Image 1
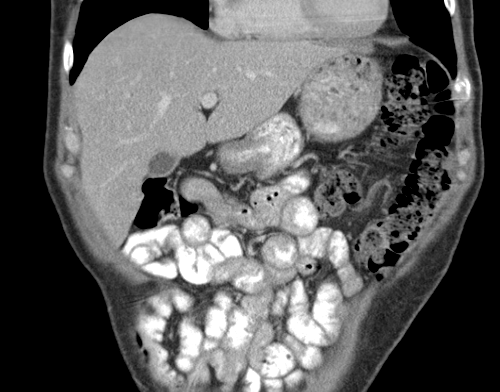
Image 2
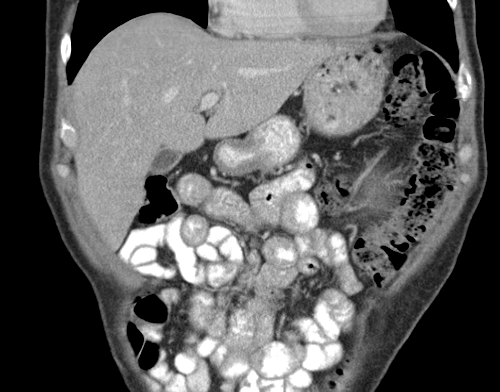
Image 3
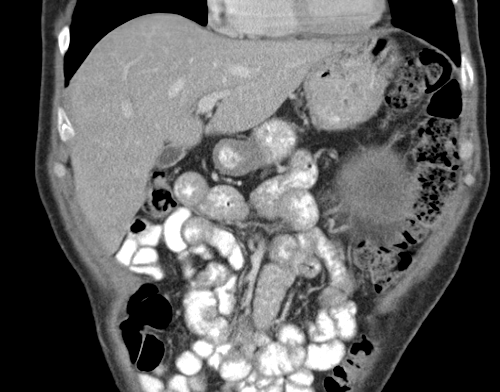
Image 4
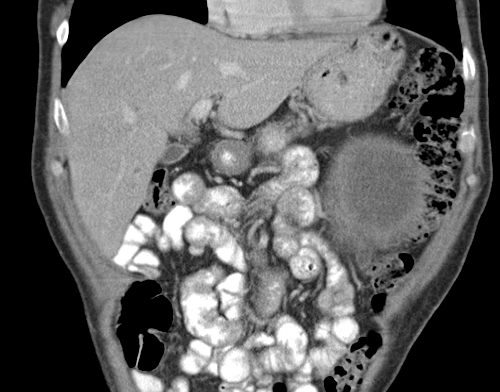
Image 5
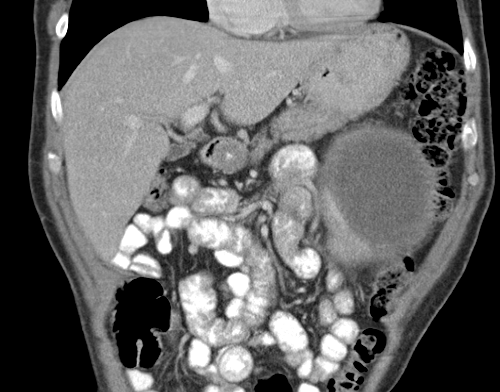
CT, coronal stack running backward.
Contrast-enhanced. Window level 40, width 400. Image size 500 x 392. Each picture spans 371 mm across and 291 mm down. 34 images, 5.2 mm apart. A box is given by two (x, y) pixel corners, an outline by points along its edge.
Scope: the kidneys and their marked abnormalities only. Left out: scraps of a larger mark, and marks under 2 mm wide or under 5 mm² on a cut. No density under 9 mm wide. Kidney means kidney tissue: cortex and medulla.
Left kidney: first seen on image 3. The left kidney shows a focal lesion that goes on past image 5.
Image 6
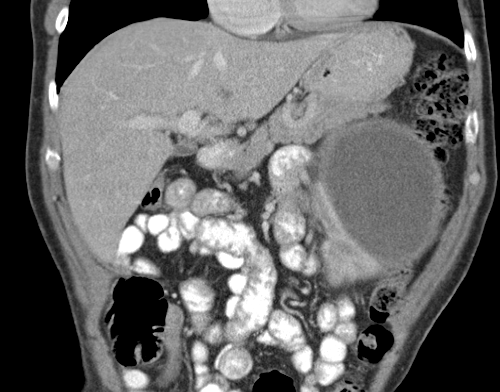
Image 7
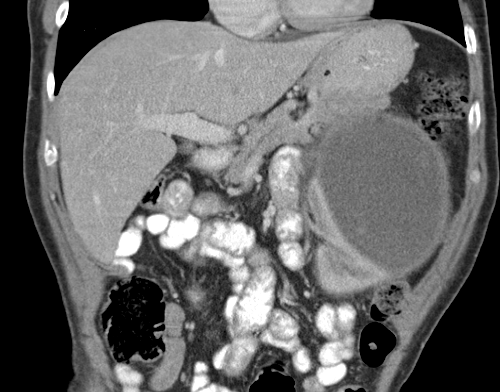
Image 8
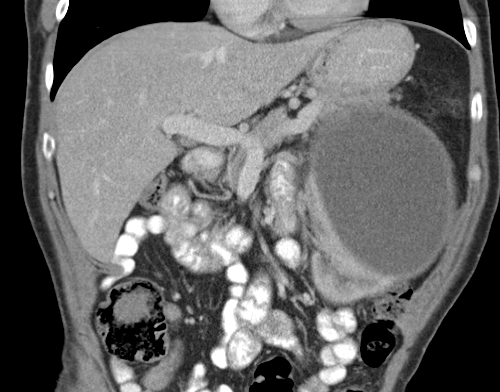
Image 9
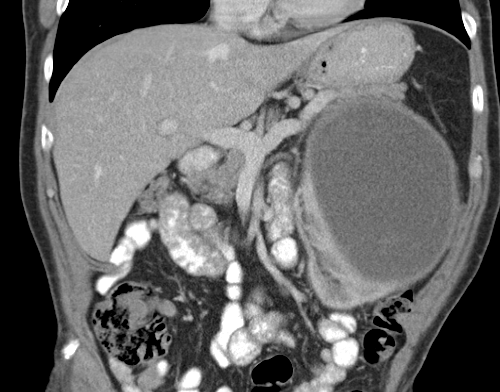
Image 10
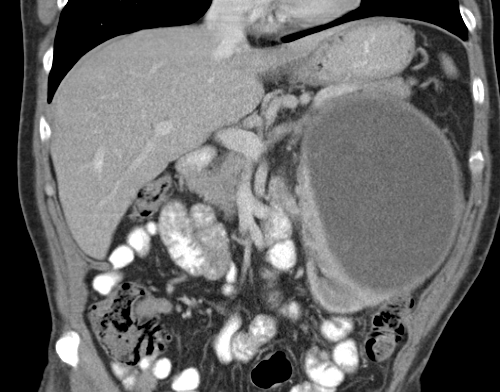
On image 7, left kidney outline (311, 156) (314, 157) (317, 167) (317, 186) (319, 194) (327, 205) (332, 219) (338, 226) (342, 238) (353, 247) (363, 258) (378, 266) (379, 269) (382, 271) (393, 272) (394, 274) (392, 276) (377, 282) (364, 285) (353, 291) (346, 293) (330, 293) (324, 288) (317, 261) (316, 221) (307, 201) (309, 191) (309, 183) (307, 176). A focal lesion on the left continues beyond image 10.
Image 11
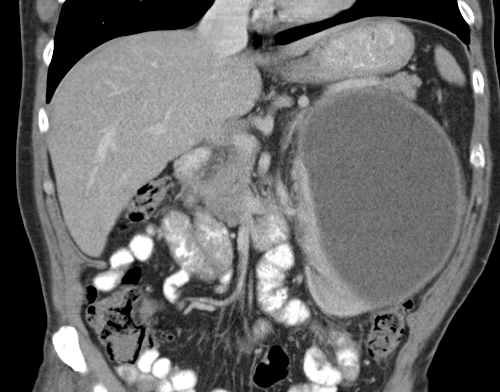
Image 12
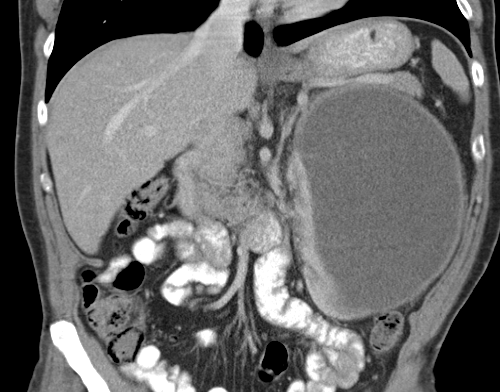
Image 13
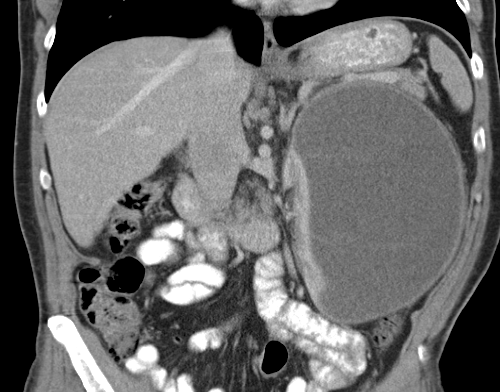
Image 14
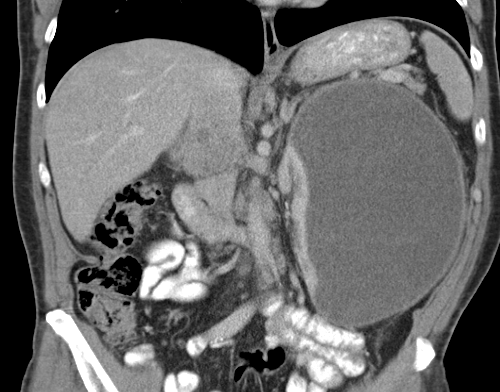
Image 14: left kidney outline (292, 142) (306, 168) (306, 201) (304, 217) (307, 242) (306, 257) (307, 260) (315, 266) (315, 283) (314, 291) (311, 294) (294, 244) (293, 221) (289, 212) (289, 199) (285, 197) (281, 191) (279, 181) (279, 168) (282, 163) (283, 156). The left kidney shows a focal lesion that goes on past image 14.
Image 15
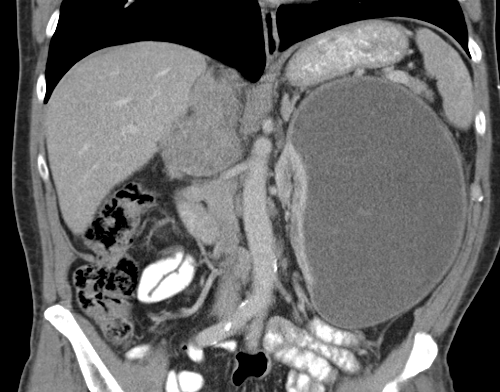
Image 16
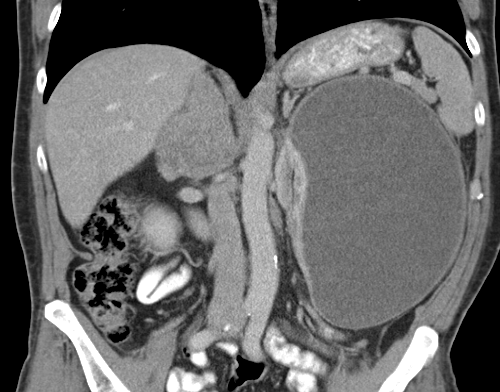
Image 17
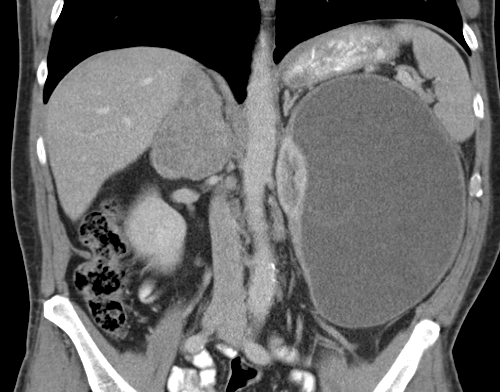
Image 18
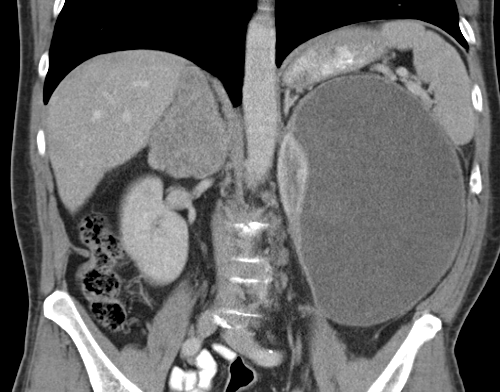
Right kidney: first seen on image 16. On image 18, right kidney (119, 176)-(190, 286) and left kidney outline (288, 128) (296, 137) (304, 153) (309, 169) (300, 213) (300, 222) (303, 234) (302, 251) (306, 267) (309, 271) (308, 275) (304, 275) (292, 245) (290, 222) (288, 215) (284, 209) (284, 205) (278, 187) (278, 153) (282, 146). The left kidney shows a focal lesion that goes on past image 18.
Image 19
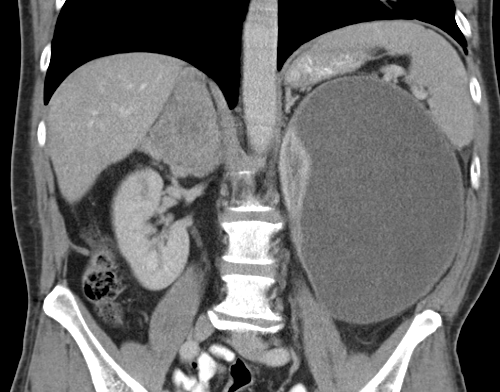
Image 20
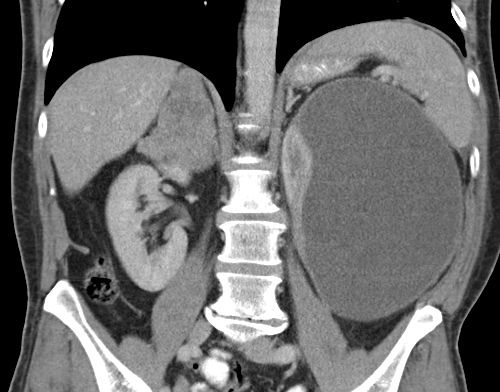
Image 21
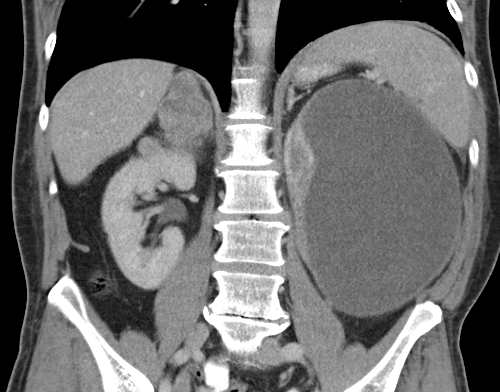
On image 19, right kidney (112, 168)-(192, 293) and left kidney outline (294, 116) (295, 119) (290, 126) (298, 135) (301, 141) (310, 167) (310, 174) (303, 195) (300, 214) (300, 219) (303, 226) (302, 251) (308, 270) (310, 273) (307, 275) (300, 263) (294, 244) (288, 210) (282, 192) (279, 175) (279, 154) (285, 139) (289, 122). The left kidney shows a focal lesion that goes on past image 21.
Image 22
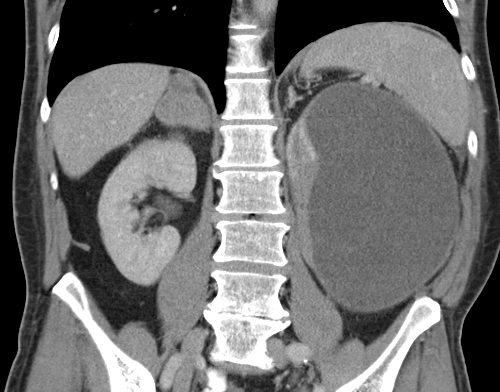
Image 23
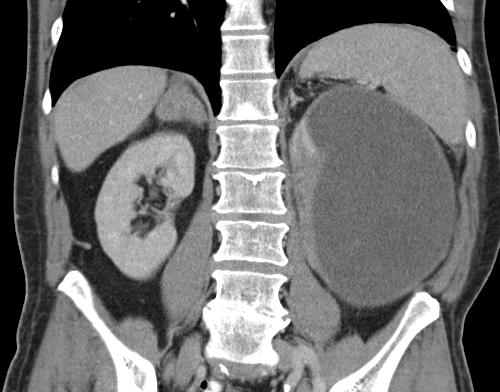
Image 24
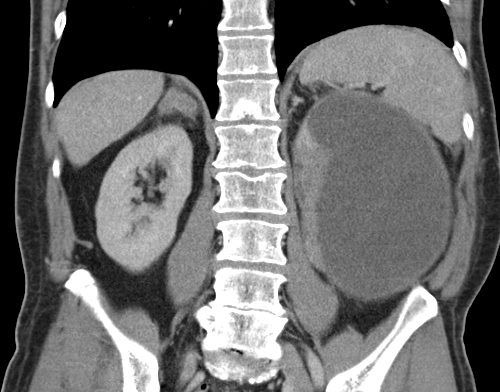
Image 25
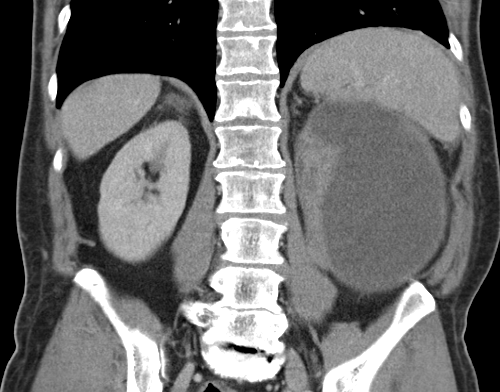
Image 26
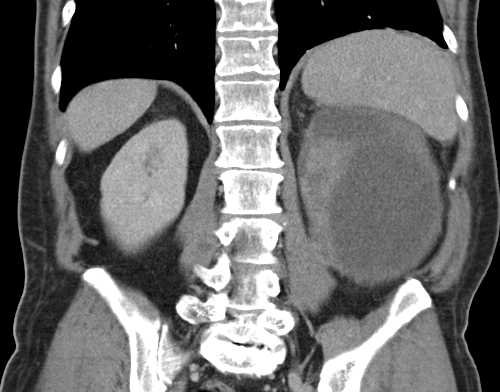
On image 26, right kidney (99, 118)-(190, 247). The left kidney shows a focal lesion that goes on past image 26.
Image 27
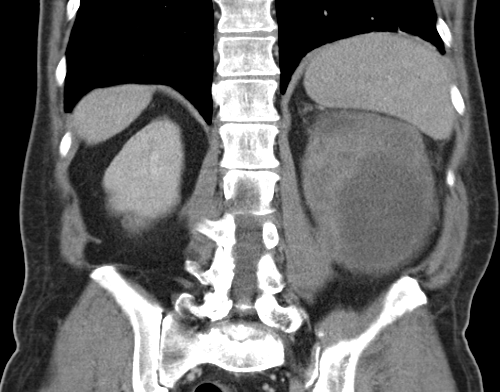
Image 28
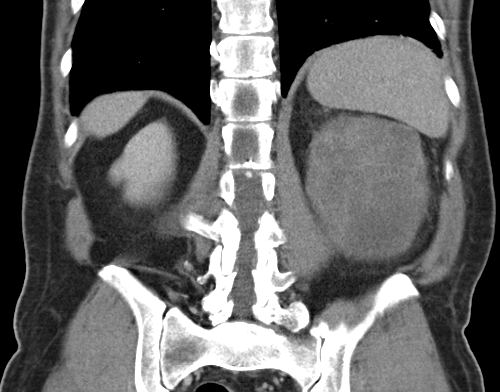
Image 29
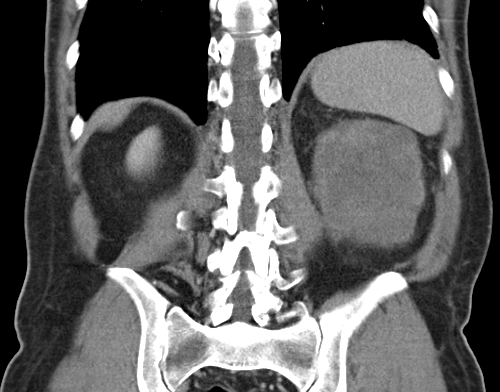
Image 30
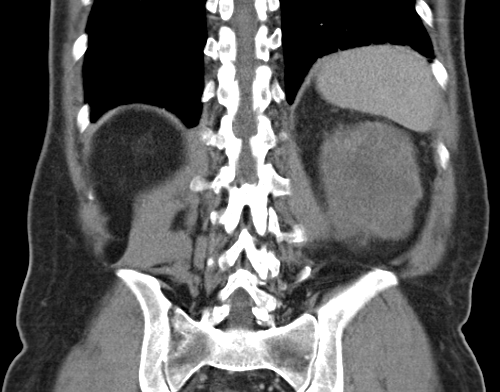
Image 28: right kidney (109, 121)-(177, 200) and left kidney outline (358, 116) (373, 116) (384, 118) (412, 130) (415, 133) (425, 155) (430, 178) (427, 194) (427, 202) (422, 212) (411, 207) (409, 198) (406, 195) (383, 186) (373, 186) (363, 192) (353, 195) (349, 206) (352, 229) (340, 238) (344, 241) (348, 250) (345, 254) (336, 249) (330, 243) (326, 233) (324, 222) (314, 206) (305, 187) (303, 173) (307, 157) (313, 142) (321, 130) (333, 121). The right kidney has a focal lesion of 6 mm, posterior mid portion, on image 27 at (122, 220)-(130, 227). Focal lesion of the left kidney, 189 mm, seen from image 2 to 29; on image 16 it is at outline (358, 75) (374, 75) (389, 79) (412, 92) (431, 109) (451, 140) (460, 157) (466, 183) (466, 220) (462, 239) (456, 255) (447, 271) (433, 290) (424, 297) (424, 299) (413, 307) (408, 308) (399, 315) (382, 324) (361, 329) (348, 329) (330, 323) (311, 303) (308, 286) (309, 280) (307, 278) (310, 273) (306, 268) (306, 261) (303, 251) (302, 229) (300, 222) (303, 194) (306, 186) (307, 170) (301, 154) (289, 137) (289, 131) (299, 106) (302, 101) (312, 91) (324, 83) (330, 82) (335, 79); attenuation near 15 HU, close to water in density. The right kidney ends on image 29.
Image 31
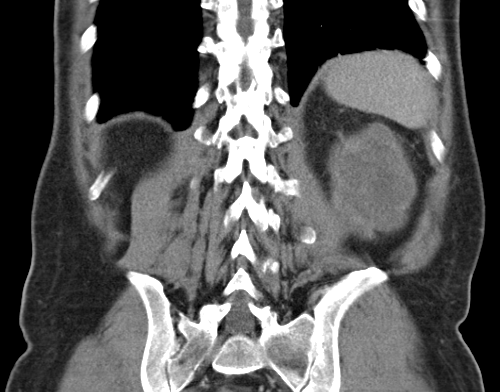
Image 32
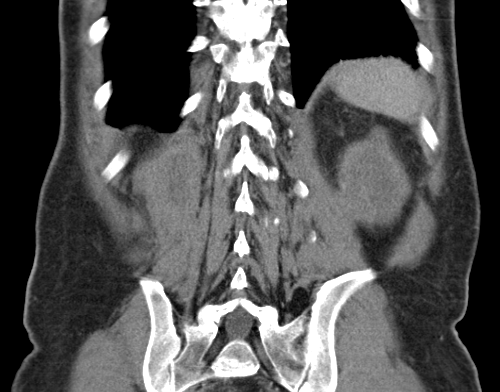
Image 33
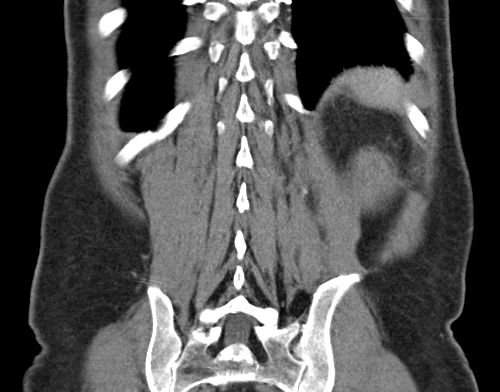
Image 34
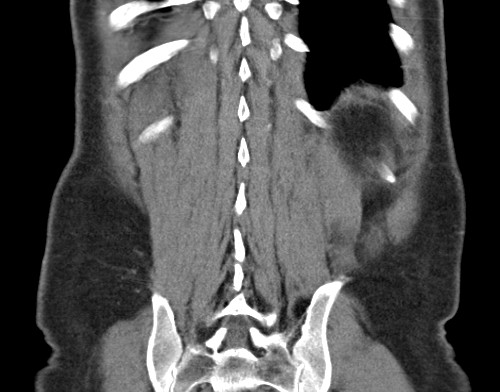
No focal lesion is marked on images 31 to 34. The left kidney ends on image 33.
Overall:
The right kidney measures about 13.5 cm from pole to pole (tissue volume about 220 mL), with one marked focal lesion.
The left kidney has about 340 mL of tissue and one marked focal lesion.